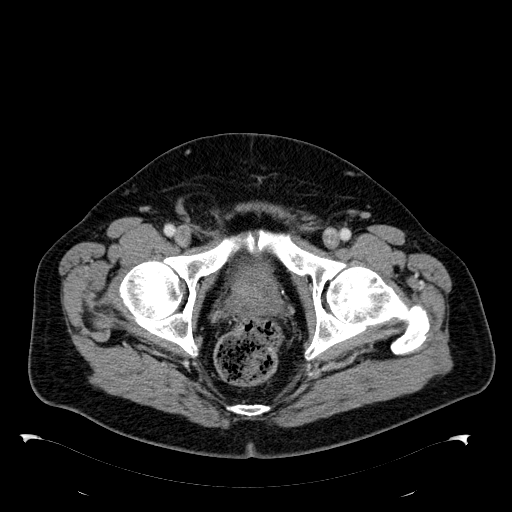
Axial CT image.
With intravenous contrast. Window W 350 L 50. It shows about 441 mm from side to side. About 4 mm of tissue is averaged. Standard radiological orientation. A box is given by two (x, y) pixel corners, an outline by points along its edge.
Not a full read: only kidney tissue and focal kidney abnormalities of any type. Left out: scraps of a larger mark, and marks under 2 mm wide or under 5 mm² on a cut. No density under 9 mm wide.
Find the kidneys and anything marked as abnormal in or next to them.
This slice is about 18 cm below the level of the kidneys and shows no kidney.